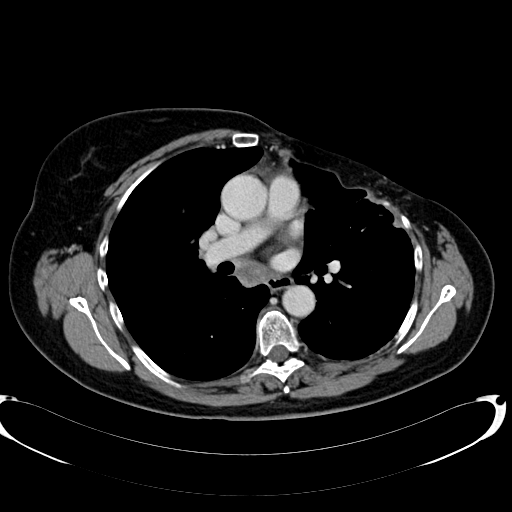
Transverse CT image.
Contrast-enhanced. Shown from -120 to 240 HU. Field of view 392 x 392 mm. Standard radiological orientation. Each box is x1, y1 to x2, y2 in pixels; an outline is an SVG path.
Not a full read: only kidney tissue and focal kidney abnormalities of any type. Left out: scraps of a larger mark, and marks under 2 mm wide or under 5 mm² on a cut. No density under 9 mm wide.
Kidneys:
No kidney is on this slice, which lies roughly 15 cm above the level of the kidneys.